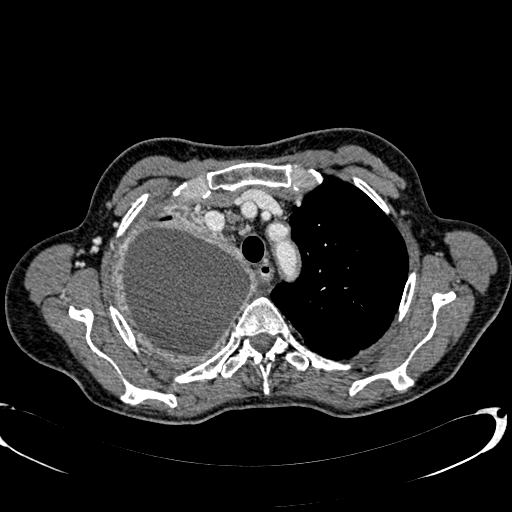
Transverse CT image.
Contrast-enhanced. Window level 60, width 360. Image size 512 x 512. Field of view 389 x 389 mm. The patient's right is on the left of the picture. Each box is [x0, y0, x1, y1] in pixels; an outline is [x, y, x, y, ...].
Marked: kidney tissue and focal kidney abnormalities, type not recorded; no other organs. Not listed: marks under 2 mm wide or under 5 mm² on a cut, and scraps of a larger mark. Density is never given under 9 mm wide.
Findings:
This slice is about 23 cm above the level of the kidney and shows no kidney.